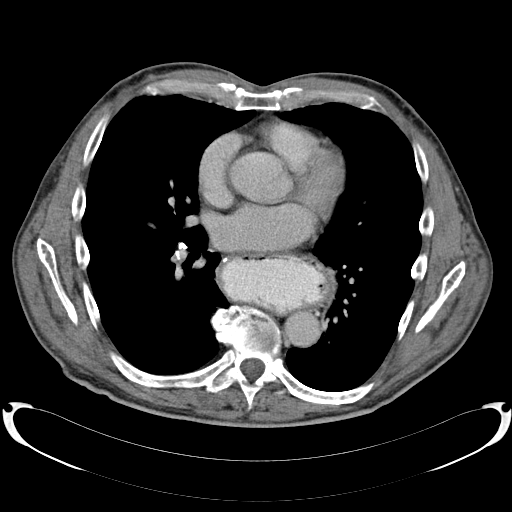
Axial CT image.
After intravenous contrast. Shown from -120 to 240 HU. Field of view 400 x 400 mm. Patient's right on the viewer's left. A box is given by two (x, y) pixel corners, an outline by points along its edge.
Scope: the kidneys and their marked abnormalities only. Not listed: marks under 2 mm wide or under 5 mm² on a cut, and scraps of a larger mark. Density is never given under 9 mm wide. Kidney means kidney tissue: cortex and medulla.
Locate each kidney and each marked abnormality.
No kidney is on this slice, which lies about 6 cm above the level of the kidneys.